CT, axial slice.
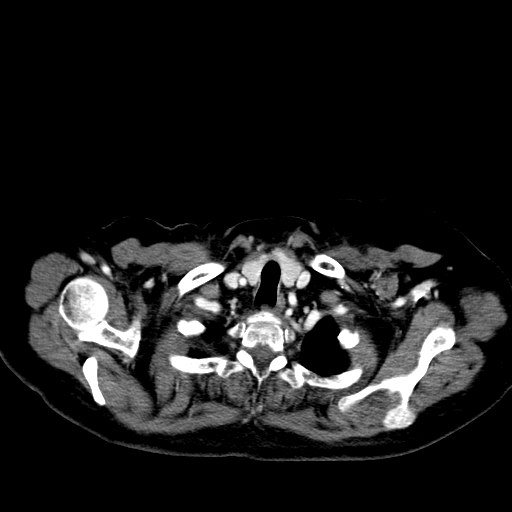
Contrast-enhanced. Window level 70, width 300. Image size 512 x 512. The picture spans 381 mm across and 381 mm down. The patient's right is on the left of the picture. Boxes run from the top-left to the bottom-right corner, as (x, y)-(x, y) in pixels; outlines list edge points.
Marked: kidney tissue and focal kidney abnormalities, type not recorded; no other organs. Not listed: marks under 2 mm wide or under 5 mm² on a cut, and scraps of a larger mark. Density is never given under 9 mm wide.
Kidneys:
The slice lies above the level of the kidneys, by roughly 20 cm; no kidney tissue is cut.